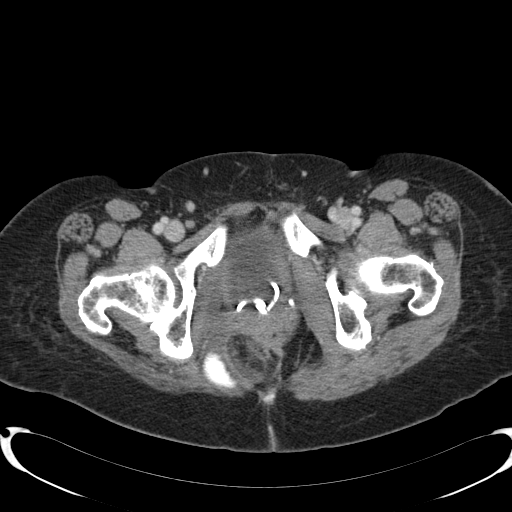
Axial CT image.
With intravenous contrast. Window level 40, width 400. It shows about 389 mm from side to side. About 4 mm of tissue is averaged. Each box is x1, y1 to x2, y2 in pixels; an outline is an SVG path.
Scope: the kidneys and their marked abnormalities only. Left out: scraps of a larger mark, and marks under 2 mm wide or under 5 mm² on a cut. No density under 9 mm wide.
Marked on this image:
No kidney is on this slice, which lies about 19 cm below the level of the kidneys.